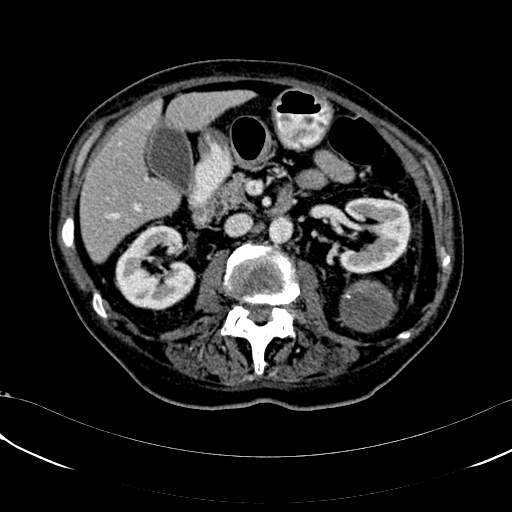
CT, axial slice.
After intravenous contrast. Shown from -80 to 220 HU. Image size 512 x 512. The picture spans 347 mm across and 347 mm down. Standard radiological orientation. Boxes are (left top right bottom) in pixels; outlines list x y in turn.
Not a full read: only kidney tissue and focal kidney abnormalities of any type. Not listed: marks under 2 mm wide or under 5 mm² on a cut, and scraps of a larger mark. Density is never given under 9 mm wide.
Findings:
Right kidney (114 224 197 312). Left kidney tissue: (337 197 412 283).
39 mm focal lesion of the left kidney, posterior part, outline (359 281 382 283 395 300 396 311 390 322 384 327 370 332 363 332 349 327 341 321 339 315 339 306 341 299 346 291 353 284); attenuation near 35 HU, similar to the adjacent parenchyma (25 HU).
No focal lesion is recorded in the right kidney on this cut.